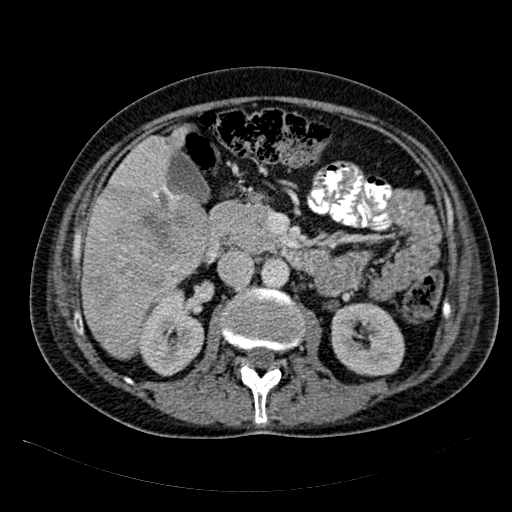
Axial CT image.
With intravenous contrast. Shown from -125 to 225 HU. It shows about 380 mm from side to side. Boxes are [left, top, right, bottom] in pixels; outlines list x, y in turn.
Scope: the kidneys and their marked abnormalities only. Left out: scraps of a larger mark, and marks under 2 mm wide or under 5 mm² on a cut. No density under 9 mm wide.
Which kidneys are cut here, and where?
Right kidney tissue: outline [170, 291, 175, 291, 182, 296, 182, 307, 185, 309, 185, 315, 187, 317, 196, 319, 204, 329, 204, 342, 199, 353, 184, 368, 169, 376, 163, 376, 157, 373, 148, 365, 143, 357, 142, 334, 152, 310, 156, 304], at the level of its upper pole. Left kidney tissue: outline [360, 304, 371, 304, 381, 307, 388, 315, 390, 315, 400, 329, 404, 342, 404, 355, 400, 368, 392, 374, 359, 375, 345, 367, 338, 361, 338, 357, 332, 347, 333, 317, 334, 319, 336, 314, 338, 314, 337, 312, 343, 310, 346, 306]; the slice crosses its lower pole.
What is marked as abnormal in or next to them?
No lesion is recorded in either kidney on this cut.